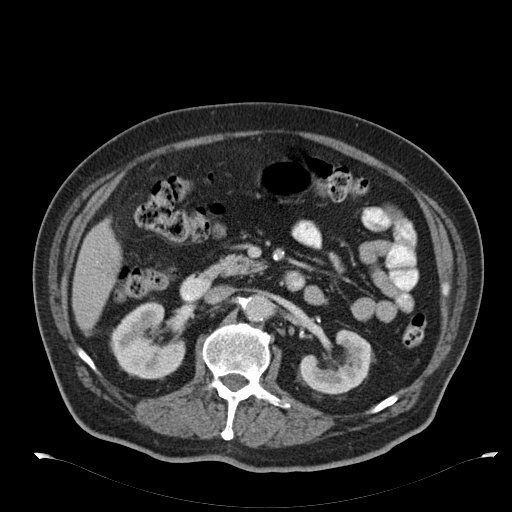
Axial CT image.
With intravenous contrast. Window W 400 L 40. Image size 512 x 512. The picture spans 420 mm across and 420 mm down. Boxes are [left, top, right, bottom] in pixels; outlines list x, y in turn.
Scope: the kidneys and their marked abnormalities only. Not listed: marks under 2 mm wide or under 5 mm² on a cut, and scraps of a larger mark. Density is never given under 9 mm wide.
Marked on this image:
Right kidney tissue: outline [150, 302, 158, 303, 163, 307, 163, 318, 162, 322, 157, 326, 157, 328, 146, 331, 145, 337, 149, 340, 149, 343, 152, 346, 161, 347, 162, 349, 162, 347, 175, 344, 178, 341, 183, 341, 185, 352, 183, 361, 176, 371, 166, 375, 163, 378, 143, 379, 140, 377, 135, 377, 134, 375, 124, 371, 121, 365, 119, 364, 115, 353, 112, 350, 111, 341, 113, 332, 122, 322, 123, 319, 129, 313, 136, 310, 138, 307, 142, 306, 144, 303], cut through its mid portion. Left kidney tissue: outline [345, 329, 360, 335, 371, 345, 371, 366, 369, 367, 367, 377, 362, 381, 360, 385, 343, 394, 325, 393, 323, 395, 318, 392, 312, 392, 311, 387, 305, 382, 300, 373, 300, 363, 302, 358, 307, 355, 316, 357, 317, 365, 320, 368, 324, 369, 325, 371, 327, 371, 328, 369, 332, 369, 333, 371, 337, 371, 339, 367, 343, 366, 347, 360, 347, 355, 344, 347, 336, 343, 336, 334, 340, 330]; the slice crosses its mid portion.
[{"finding": "focal abnormality", "kidney": "left", "notes": "seen only at its margin on this cut", "location": "[311, 392, 323, 402]"}]